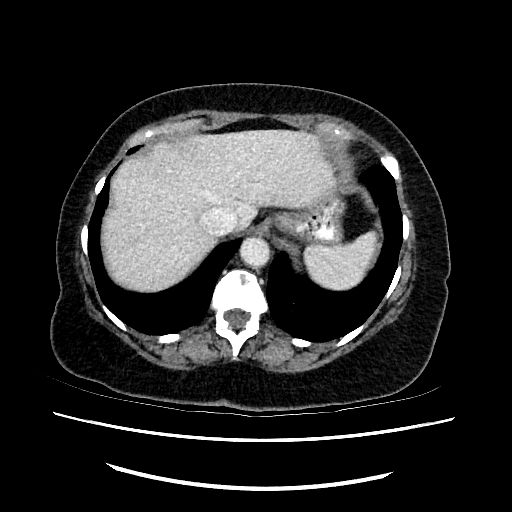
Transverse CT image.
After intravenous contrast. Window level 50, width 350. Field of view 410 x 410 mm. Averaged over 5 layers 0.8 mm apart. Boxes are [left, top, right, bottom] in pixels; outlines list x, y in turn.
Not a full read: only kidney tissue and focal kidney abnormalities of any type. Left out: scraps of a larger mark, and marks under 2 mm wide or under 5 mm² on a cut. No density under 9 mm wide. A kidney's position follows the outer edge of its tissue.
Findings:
No kidney is on this slice, which lies about 3 cm above the level of the kidneys.